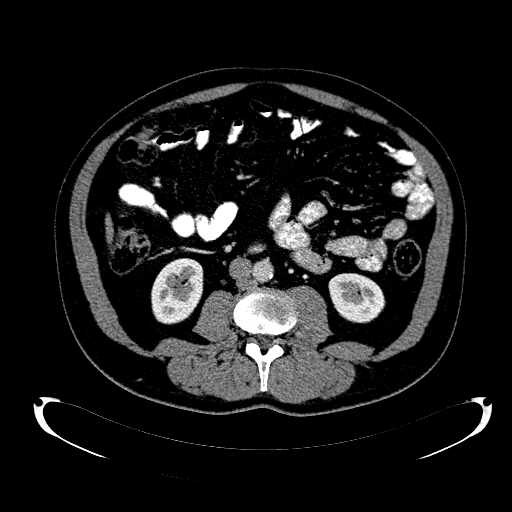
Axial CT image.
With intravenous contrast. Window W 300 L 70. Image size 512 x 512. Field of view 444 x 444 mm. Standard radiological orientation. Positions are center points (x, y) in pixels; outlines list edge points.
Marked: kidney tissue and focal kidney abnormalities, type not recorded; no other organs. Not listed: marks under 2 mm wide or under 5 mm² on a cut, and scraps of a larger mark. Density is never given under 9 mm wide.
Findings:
Right kidney tissue: outline (178, 258) (194, 259) (201, 265) (203, 269) (204, 287) (200, 301) (196, 309) (185, 320) (169, 325) (161, 323) (155, 318) (151, 305) (151, 294) (154, 283) (160, 271), cut through its lower pole. Left kidney tissue: outline (342, 273) (356, 273) (369, 277) (376, 282) (381, 288) (383, 295) (385, 297) (385, 305) (382, 312) (377, 317) (368, 322) (356, 323) (344, 319) (338, 312) (333, 305) (329, 284) (335, 276), cut through its lower pole.
No lesion is recorded in either kidney on this cut.